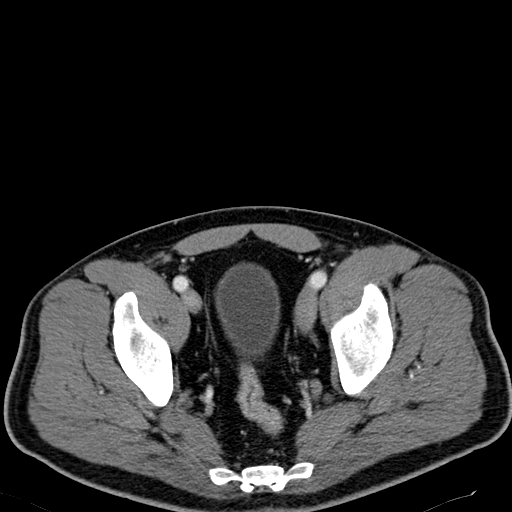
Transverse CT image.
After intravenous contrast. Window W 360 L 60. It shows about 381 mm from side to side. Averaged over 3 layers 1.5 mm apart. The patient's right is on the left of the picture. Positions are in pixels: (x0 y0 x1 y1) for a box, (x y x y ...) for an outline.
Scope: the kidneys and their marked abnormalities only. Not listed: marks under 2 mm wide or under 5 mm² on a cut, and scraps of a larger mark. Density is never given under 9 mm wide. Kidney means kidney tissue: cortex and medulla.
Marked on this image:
The slice lies below the level of the kidneys, by roughly 15 cm; no kidney tissue is cut.